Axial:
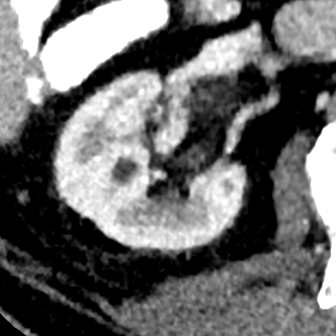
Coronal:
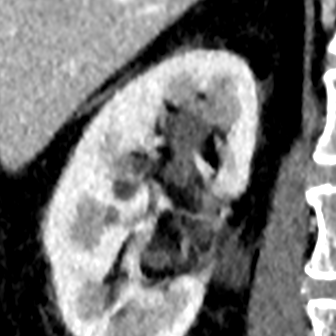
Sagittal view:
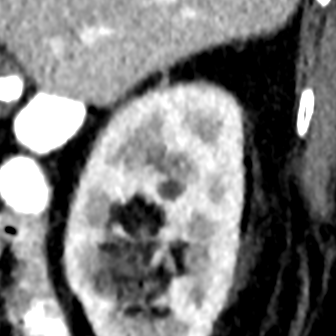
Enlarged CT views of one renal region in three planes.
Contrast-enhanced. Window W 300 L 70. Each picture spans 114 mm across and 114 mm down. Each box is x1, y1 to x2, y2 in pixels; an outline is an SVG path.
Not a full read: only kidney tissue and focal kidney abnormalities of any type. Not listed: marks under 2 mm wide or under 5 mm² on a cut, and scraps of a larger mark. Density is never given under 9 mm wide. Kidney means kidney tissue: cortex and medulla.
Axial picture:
Right kidney tissue: x1=54 y1=68 x2=247 y2=253, at the level of its middle third.
[{"finding": "abnormality", "kidney": "right", "size": "10 mm", "location": "outline M119 158H129L135 161L138 165L137 173L134 176L131 182L128 184H116L111 179V171L116 163V160Z"}]
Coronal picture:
Right kidney tissue: x1=40 y1=45 x2=262 y2=335 (partly outside the picture).
[{"finding": "abnormality", "kidney": "right", "site": "middle third", "size": "10 mm", "location": "outline M116 180H128L140 183V187L136 194V196L130 202L121 203L114 199L111 190V184L112 182Z"}]
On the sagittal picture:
The right renal parenchyma is at x1=61 y1=82 x2=246 y2=335 (cut off by the picture's edge).
[{"finding": "abnormality", "kidney": "right", "site": "middle third", "size": "10 mm", "location": "outline M170 179H176L184 182L186 185V189L183 194L175 202L167 203L161 199L157 190V184L159 182H163Z"}]
Axial x1=109 y1=156 x2=140 y2=186, coronal x1=109 y1=178 x2=142 y2=205 and sagittal x1=155 y1=177 x2=188 y2=205 show the same abnormality: right kidney, middle third, 10 x 10 x 8 mm (transverse x AP x craniocaudal).